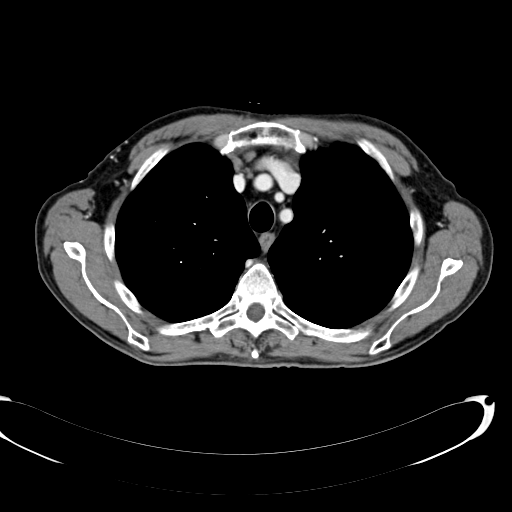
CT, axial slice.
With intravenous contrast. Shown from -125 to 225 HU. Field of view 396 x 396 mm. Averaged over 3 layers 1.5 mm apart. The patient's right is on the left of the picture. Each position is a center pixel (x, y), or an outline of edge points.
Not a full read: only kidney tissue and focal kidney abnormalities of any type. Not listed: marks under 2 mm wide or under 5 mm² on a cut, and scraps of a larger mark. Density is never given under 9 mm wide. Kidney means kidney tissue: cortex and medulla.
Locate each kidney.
This slice is about 21 cm above the level of the kidney and shows no kidney.
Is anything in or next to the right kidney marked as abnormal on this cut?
No.
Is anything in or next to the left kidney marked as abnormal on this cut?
No.